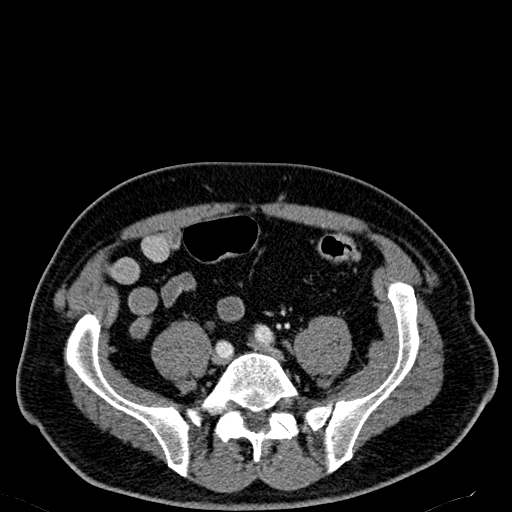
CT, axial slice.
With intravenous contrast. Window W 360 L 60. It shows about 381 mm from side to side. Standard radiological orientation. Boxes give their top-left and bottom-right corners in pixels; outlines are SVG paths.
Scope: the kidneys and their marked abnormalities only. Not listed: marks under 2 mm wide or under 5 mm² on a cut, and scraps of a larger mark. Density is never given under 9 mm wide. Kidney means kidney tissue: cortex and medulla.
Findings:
This slice is about 8 cm below the level of the kidneys and shows no kidney.